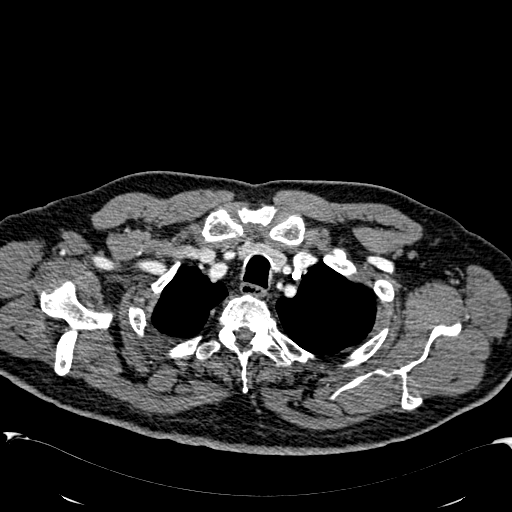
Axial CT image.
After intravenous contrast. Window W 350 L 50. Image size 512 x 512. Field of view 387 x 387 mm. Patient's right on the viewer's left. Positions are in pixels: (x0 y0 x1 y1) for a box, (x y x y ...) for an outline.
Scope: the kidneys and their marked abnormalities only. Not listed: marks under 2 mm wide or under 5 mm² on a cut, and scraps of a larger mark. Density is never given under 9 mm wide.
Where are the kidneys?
This slice is about 23 cm above the level of the kidneys and shows no kidney.
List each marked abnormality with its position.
None.